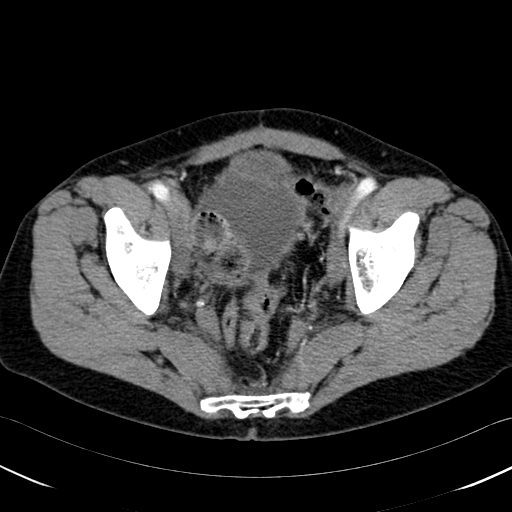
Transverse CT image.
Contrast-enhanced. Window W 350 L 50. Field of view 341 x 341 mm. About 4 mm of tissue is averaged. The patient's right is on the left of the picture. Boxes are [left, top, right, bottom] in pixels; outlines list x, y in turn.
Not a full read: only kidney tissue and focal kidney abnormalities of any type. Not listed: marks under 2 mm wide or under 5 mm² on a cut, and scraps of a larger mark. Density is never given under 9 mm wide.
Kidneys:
The slice lies below the level of the kidneys, by about 15 cm; no kidney tissue is cut.